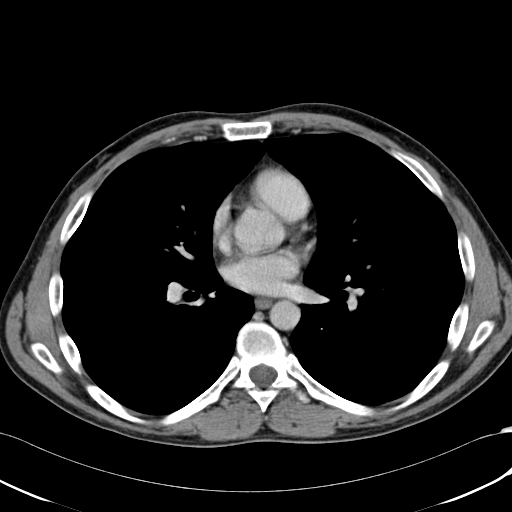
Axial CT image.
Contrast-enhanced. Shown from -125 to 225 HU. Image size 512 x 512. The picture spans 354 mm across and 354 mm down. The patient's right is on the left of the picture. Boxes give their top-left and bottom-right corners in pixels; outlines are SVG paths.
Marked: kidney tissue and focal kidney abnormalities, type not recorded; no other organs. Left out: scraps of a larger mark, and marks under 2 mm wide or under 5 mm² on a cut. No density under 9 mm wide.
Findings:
The slice lies above the level of the kidneys, by about 14 cm; no kidney tissue is cut.